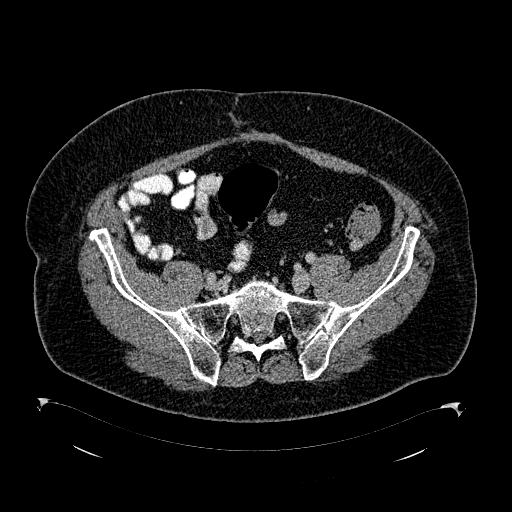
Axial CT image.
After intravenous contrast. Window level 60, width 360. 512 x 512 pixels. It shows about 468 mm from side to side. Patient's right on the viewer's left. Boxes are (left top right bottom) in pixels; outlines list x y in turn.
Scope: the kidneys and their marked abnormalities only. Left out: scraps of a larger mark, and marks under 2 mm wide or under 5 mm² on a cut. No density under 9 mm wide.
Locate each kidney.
This slice is about 11 cm below the level of the kidneys and shows no kidney.
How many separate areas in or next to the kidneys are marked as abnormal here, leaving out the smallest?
None.